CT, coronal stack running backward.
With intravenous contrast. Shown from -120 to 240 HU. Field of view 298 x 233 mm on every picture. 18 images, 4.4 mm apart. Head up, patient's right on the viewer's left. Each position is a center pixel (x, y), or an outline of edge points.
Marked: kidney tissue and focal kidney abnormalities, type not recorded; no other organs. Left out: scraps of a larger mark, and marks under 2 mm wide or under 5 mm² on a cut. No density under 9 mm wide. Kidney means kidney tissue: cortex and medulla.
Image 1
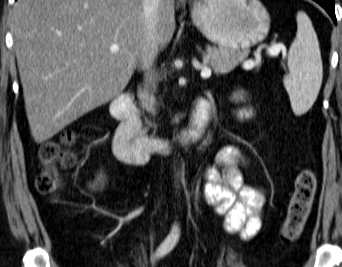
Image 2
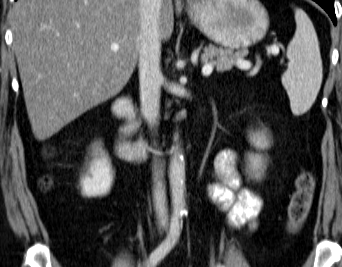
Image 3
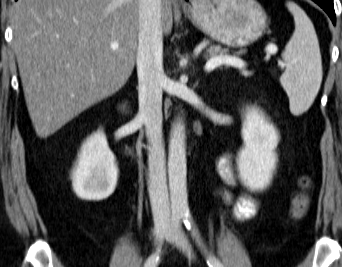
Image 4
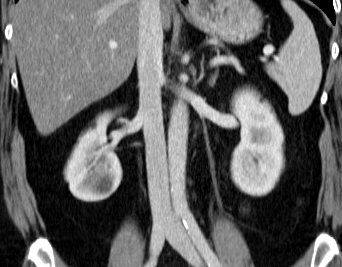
Left kidney: first seen on image 2. Right kidney: first seen on image 2. A marked area on the right continues beyond image 4.
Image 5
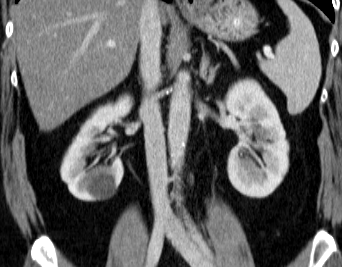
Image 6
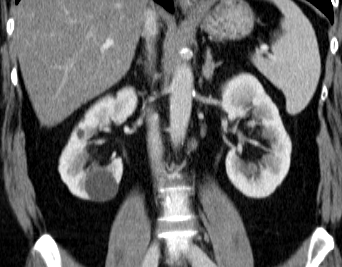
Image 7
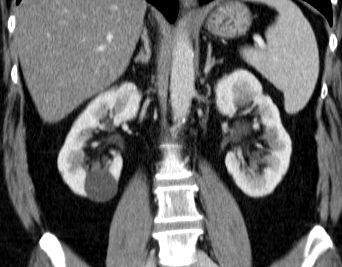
On image 5, right kidney outline (124, 95) (129, 95) (131, 99) (131, 108) (129, 113) (123, 118) (110, 122) (108, 124) (106, 128) (96, 137) (96, 141) (92, 151) (85, 158) (85, 167) (87, 169) (90, 169) (100, 164) (111, 163) (115, 158) (120, 158) (122, 160) (123, 165) (122, 181) (117, 187) (116, 179) (110, 172) (88, 172) (86, 174) (89, 177) (92, 178) (88, 182) (88, 190) (96, 201) (86, 202) (80, 200) (73, 195) (62, 178) (61, 167) (64, 156) (71, 143) (77, 136) (81, 134) (80, 131) (82, 126) (91, 117) (92, 114) (101, 106) (113, 104) and left kidney center (257, 139). Focal lesion of the right kidney, anterior interpolar region, 10 by 8 mm, on images 5 to 6, widest on image 6 at center (80, 134). A further marked area on the right goes on past image 7. A marked area on the left continues beyond image 7.
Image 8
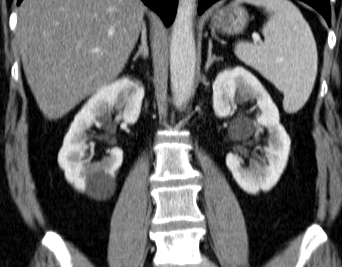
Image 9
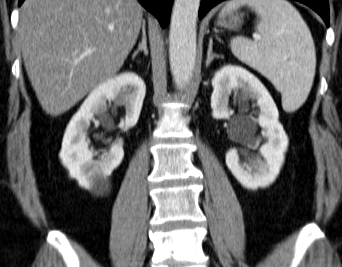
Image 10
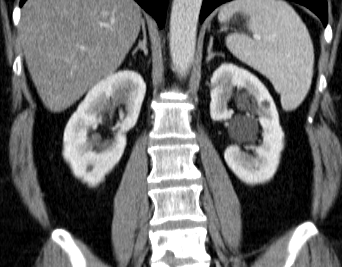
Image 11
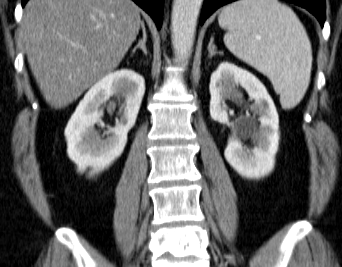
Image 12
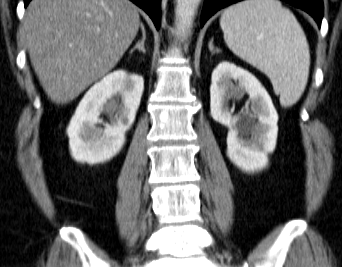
Image 9: right kidney outline (124, 73) (133, 73) (138, 75) (145, 84) (145, 97) (142, 103) (139, 119) (134, 126) (131, 128) (126, 128) (124, 120) (125, 108) (122, 105) (118, 105) (115, 102) (109, 102) (107, 111) (101, 115) (97, 115) (94, 117) (93, 121) (86, 131) (88, 145) (91, 149) (93, 149) (94, 157) (97, 159) (118, 140) (122, 140) (123, 156) (121, 162) (109, 177) (103, 174) (98, 174) (89, 178) (88, 180) (91, 184) (91, 189) (87, 189) (79, 184) (76, 181) (76, 179) (69, 174) (62, 163) (60, 154) (62, 149) (64, 133) (73, 116) (94, 88) and left kidney outline (228, 64) (244, 67) (252, 74) (254, 74) (259, 81) (261, 81) (277, 106) (279, 121) (288, 138) (288, 146) (285, 154) (285, 159) (281, 166) (279, 174) (272, 184) (266, 187) (257, 189) (246, 188) (234, 177) (226, 164) (226, 153) (231, 149) (237, 151) (242, 161) (245, 161) (250, 158) (261, 158) (261, 148) (266, 141) (263, 128) (259, 123) (260, 111) (257, 106) (257, 102) (252, 98) (241, 98) (240, 91) (238, 89) (235, 90) (230, 96) (229, 116) (226, 119) (216, 119) (212, 114) (211, 95) (214, 90) (212, 81) (217, 71). Focal lesion of the right kidney, posteromedial lower pole, 32 by 30 mm, on images 3 to 9, widest on image 7 at center (101, 186); attenuation near 10 HU, close to water in density, darker than the nearby kidney tissue (about 175 HU). 6 by 4 mm focal lesion of the right kidney, posterolateral lower pole, seen on image 9, center (74, 178). The right kidney has a focal lesion of 8 by 6 mm, posterior lower pole, on image 10 at center (90, 169). 10 by 7 mm focal lesion of the left kidney, lateral part, at the junction of the interpolar region and upper pole, on images 10 to 11, widest on image 10 at center (266, 104). Marked area at the sinus of the left kidney, on images 7 to 12, widest on image 9 at center (242, 126); lesion or part of the collecting system, not told apart; mean about 10 HU, near water density, lower than the kidney tissue beside it (about 160 HU). The right kidney has a focal lesion of 8 by 6 mm, medial part, at the junction of the interpolar region and upper pole, seen from image 11 to 12; on image 12 it is at center (125, 120). Another marked area on the left continues beyond image 12.
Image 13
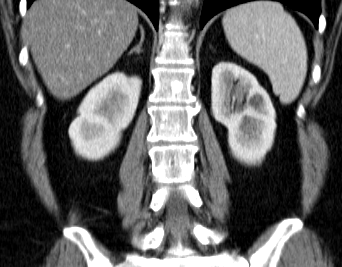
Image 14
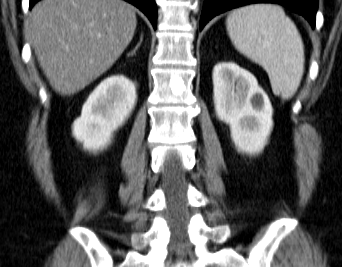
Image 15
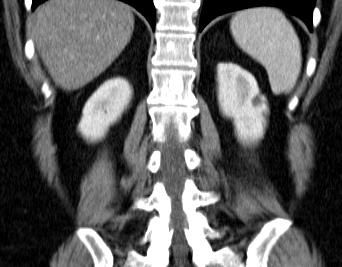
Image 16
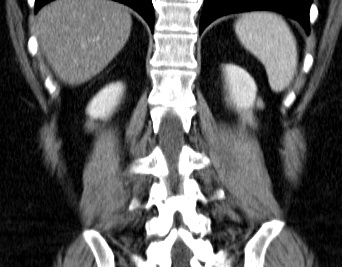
Image 14: right kidney center (105, 112) and left kidney center (242, 106). Focal lesion of the left kidney, posteromedial upper pole, 16 by 11 mm, on images 13 to 14, widest on image 13 at center (228, 79); average density 70 HU, hypodense to the adjacent parenchyma (140 HU). Focal lesion of the left kidney, posterolateral part, at the junction of the interpolar region and upper pole, 16 by 13 mm, seen from image 12 to 15; on image 14 it is at center (257, 100); about 20 HU inside, hypodense to the adjacent parenchyma (175 HU). The right kidney has a focal lesion of 6 by 4 mm, posterior upper pole, on image 15 at center (105, 112).
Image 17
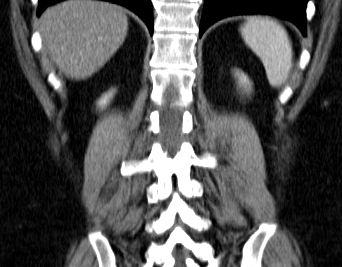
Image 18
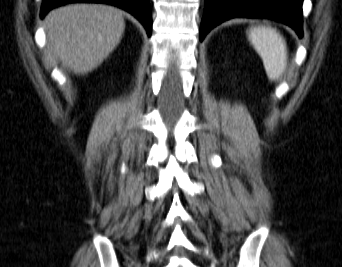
The left kidney ends on image 17. Right kidney: last seen on image 17.
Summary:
The right kidney measures about 12.5 cm from pole to pole (tissue volume about 160 mL), with six marked areas.
Left kidney: about 13 cm long, about 180 mL of kidney tissue, four marked areas.